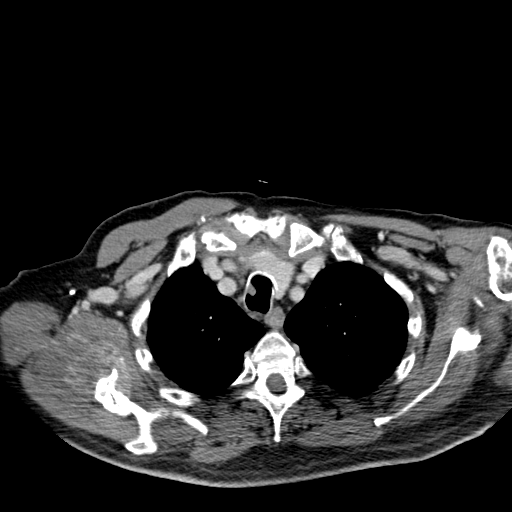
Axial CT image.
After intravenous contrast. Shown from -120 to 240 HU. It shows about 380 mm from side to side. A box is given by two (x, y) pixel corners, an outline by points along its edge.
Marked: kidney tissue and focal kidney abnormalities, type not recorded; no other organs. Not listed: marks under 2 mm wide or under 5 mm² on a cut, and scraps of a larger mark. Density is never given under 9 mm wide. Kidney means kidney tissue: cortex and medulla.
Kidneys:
No kidney is on this slice, which lies roughly 24 cm above the level of the kidney.